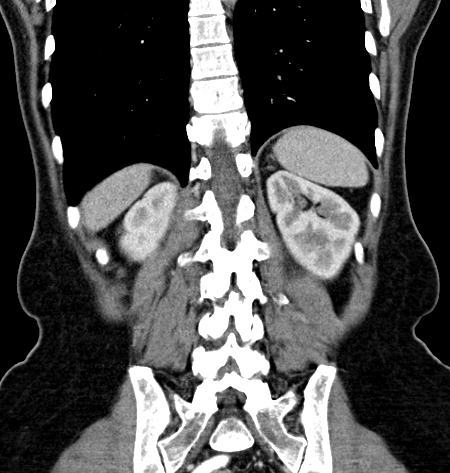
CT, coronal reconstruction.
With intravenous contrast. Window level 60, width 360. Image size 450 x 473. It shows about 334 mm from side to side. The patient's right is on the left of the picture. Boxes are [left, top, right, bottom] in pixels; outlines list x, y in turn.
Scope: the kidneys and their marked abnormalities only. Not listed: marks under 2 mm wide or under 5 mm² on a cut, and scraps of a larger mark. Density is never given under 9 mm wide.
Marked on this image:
The right renal parenchyma is at [119, 182, 177, 262]. Left kidney [266, 169, 361, 280].
No focal abnormality is marked in either kidney on this image.